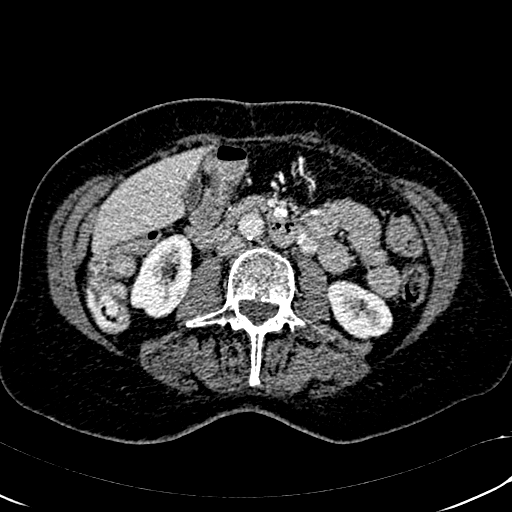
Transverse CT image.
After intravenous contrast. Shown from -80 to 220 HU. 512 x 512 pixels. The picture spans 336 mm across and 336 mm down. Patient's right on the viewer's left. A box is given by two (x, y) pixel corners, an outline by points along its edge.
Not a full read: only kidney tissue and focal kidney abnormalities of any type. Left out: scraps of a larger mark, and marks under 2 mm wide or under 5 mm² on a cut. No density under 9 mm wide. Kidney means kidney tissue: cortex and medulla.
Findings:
Right kidney tissue: (129, 233)-(194, 319). The left renal parenchyma is at (326, 280)-(394, 339); the slice crosses its lower third.
No focal abnormality is marked in either kidney on this image.